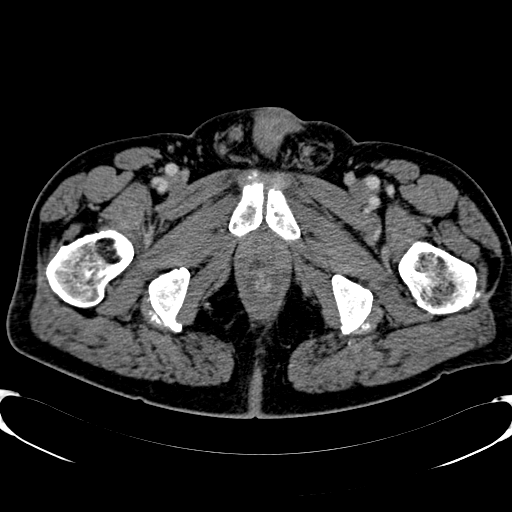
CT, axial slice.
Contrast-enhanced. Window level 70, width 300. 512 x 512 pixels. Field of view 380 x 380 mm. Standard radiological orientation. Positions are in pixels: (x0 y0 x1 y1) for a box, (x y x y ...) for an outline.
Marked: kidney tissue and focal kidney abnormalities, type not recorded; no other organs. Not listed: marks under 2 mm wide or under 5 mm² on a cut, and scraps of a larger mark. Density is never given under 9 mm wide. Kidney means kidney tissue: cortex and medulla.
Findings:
No kidney is on this slice, which lies about 21 cm below the level of the kidneys.